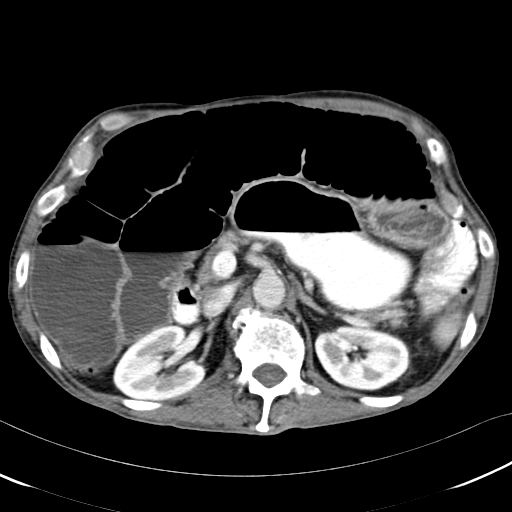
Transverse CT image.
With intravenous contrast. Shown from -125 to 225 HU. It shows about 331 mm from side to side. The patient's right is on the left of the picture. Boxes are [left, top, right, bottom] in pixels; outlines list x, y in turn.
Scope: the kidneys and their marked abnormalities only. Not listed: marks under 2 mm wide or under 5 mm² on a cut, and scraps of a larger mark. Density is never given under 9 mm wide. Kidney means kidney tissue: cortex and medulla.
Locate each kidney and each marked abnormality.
Right kidney tissue: outline [165, 327, 182, 328, 185, 333, 185, 340, 177, 348, 167, 350, 162, 355, 159, 360, 160, 369, 157, 373, 158, 374, 160, 376, 168, 376, 176, 372, 189, 361, 196, 361, 205, 370, 201, 382, 191, 390, 177, 395, 179, 396, 174, 396, 166, 399, 139, 399, 131, 395, 128, 395, 115, 383, 115, 370, 118, 364, 124, 358, 125, 355, 142, 339, 154, 333, 157, 330], at the level of its interpolar region. Left kidney tissue: outline [355, 327, 382, 332, 404, 344, 407, 349, 407, 368, 394, 381, 376, 390, 355, 389, 339, 383, 324, 369, 318, 359, 315, 350, 316, 340, 325, 335, 330, 336, 334, 331, 340, 328], at the level of its interpolar region.
No focal abnormality is marked in either kidney on this image.